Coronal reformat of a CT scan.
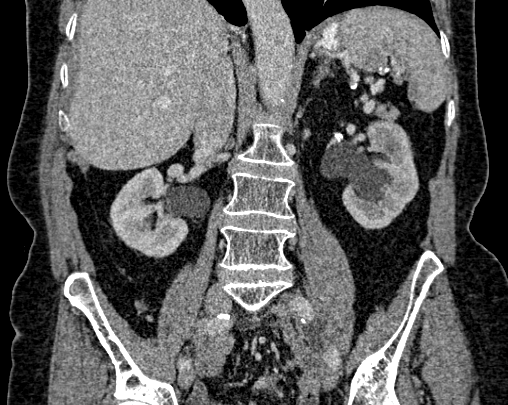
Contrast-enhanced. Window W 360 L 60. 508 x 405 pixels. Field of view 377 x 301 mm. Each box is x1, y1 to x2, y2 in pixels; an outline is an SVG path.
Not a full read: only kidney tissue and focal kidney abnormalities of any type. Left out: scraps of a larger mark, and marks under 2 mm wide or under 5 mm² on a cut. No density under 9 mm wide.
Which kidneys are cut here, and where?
The right renal parenchyma is at x1=109 y1=166 x2=190 y2=259. The left renal parenchyma is at x1=340 y1=120 x2=421 y2=231.
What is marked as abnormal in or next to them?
No focal abnormality is marked in either kidney on this image.